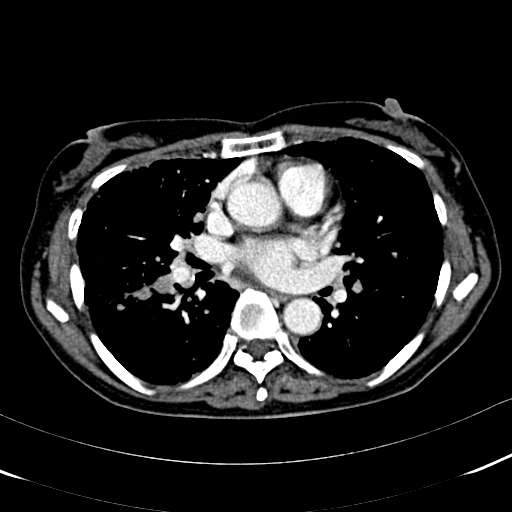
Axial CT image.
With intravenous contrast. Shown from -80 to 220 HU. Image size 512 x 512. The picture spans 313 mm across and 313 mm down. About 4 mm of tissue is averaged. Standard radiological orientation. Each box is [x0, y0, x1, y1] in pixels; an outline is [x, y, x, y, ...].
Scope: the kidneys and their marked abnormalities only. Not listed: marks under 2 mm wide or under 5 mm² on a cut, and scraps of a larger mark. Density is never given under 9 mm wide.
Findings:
The slice lies above the level of the kidneys, by roughly 10 cm; no kidney tissue is cut.